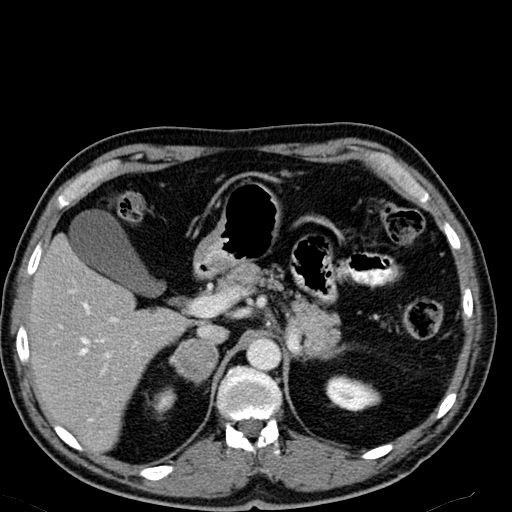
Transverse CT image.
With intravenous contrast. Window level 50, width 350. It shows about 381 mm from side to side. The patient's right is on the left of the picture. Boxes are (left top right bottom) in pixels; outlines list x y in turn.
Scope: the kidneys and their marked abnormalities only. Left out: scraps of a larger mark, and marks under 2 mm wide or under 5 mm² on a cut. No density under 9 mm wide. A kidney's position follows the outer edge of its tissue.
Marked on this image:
The right renal parenchyma is at (156 388 177 413), at the level of its upper pole. Left kidney (325 376 381 412), at the level of its upper pole.
No focal abnormality is marked in either kidney on this image.